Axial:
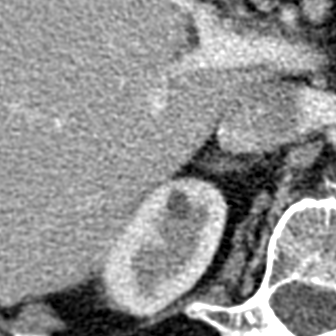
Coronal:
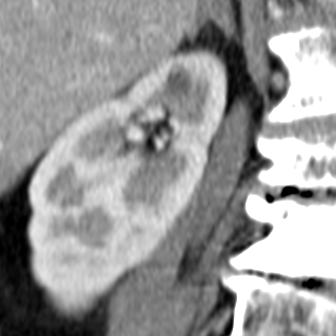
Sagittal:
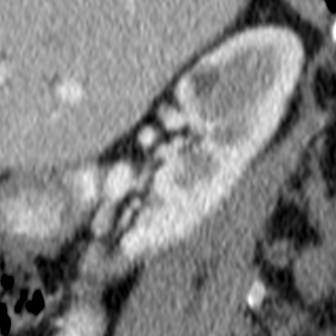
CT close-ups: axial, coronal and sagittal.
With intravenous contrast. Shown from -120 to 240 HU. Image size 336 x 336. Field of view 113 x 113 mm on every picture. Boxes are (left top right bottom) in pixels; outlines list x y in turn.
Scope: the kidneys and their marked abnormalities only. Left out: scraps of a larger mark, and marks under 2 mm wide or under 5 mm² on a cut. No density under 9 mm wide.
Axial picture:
Right kidney (97 176 228 319); the slice crosses its upper pole.
Focal abnormality of the right kidney, anterior part, 10 mm, outline (175 192 180 192 187 199 187 201 191 207 189 219 173 219 168 214 168 203 170 201 172 195).
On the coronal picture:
Right kidney (26 51 229 312).
- 8 mm focal abnormality of the right kidney, upper pole, outline (171 73 186 73 189 76 190 79 189 89 186 91 169 91 167 89 167 81 169 75).
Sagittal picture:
Right kidney (120 21 305 260).
The right kidney has a focal abnormality of 9 mm, anterior upper pole, outline (208 72 216 72 219 74 219 81 215 85 214 89 212 91 198 91 196 90 192 80 193 74 195 73 207 73).
The focal abnormality at (166 190 193 221) (axial), (165 71 192 93) (coronal) and (190 70 221 93) (sagittal) is one and the same: right kidney, anterior upper pole, 8 x 9 x 6 mm (transverse x AP x craniocaudal).